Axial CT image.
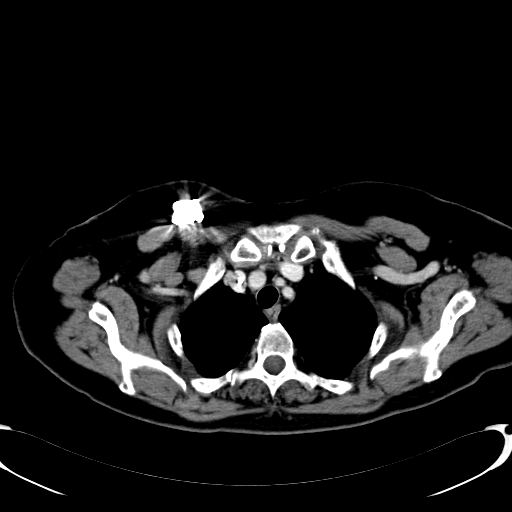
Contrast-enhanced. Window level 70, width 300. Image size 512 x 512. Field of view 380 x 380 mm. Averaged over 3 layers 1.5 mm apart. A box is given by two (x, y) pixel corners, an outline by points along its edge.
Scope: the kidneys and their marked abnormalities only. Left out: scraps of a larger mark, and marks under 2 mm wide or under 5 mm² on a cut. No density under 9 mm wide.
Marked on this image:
This slice is roughly 22 cm above the level of the kidneys and shows no kidney.